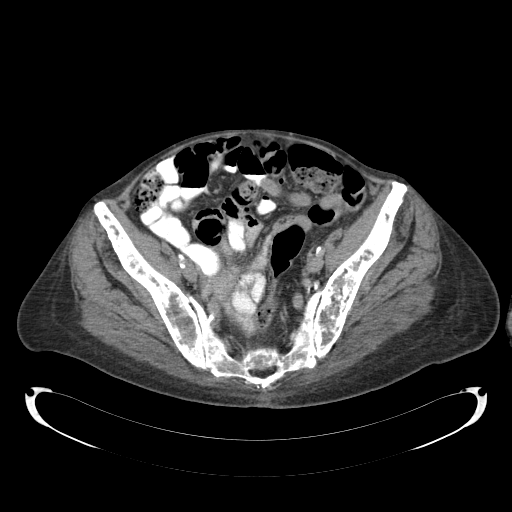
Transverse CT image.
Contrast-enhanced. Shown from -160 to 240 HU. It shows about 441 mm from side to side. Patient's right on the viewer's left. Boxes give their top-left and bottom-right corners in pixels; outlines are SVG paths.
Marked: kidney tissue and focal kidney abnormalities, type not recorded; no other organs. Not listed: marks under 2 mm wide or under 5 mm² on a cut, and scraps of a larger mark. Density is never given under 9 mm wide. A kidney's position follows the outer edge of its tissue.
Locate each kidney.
The slice lies below the level of the kidneys, by roughly 5 cm; no kidney tissue is cut.
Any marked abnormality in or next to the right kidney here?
No.
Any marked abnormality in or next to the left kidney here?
No.